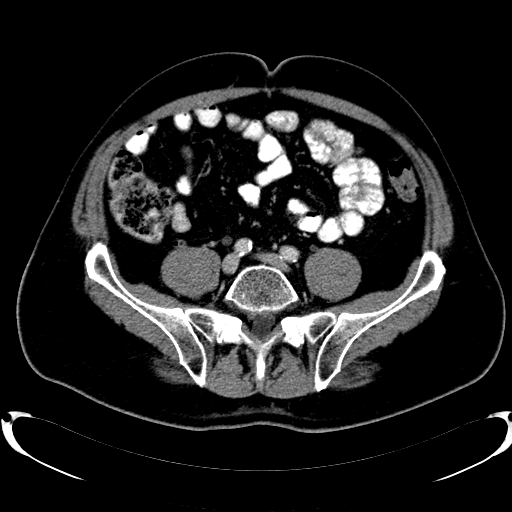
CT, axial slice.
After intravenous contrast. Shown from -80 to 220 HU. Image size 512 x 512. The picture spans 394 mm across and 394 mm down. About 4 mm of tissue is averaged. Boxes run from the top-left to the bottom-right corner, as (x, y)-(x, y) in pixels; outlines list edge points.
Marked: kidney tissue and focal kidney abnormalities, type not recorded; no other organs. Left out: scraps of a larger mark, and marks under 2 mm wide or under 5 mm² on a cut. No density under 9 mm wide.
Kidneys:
No kidney is on this slice, which lies roughly 6 cm below the level of the kidneys.